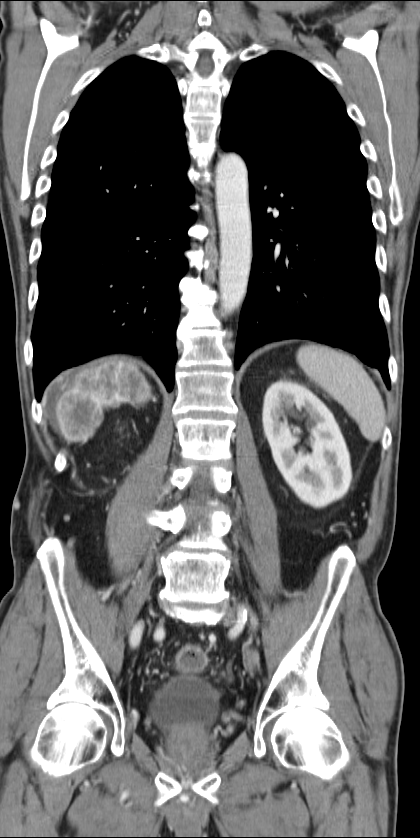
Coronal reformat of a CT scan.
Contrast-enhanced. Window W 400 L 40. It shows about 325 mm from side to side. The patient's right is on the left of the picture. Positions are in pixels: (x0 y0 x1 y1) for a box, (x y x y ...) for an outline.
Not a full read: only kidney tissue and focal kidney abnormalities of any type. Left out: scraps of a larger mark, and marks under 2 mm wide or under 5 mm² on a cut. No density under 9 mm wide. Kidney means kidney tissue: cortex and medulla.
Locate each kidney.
The right kidney is absent. The left renal parenchyma is at (261 377 354 509).
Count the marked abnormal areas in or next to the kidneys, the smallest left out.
None.
The left kidney shows no marked lesion here.